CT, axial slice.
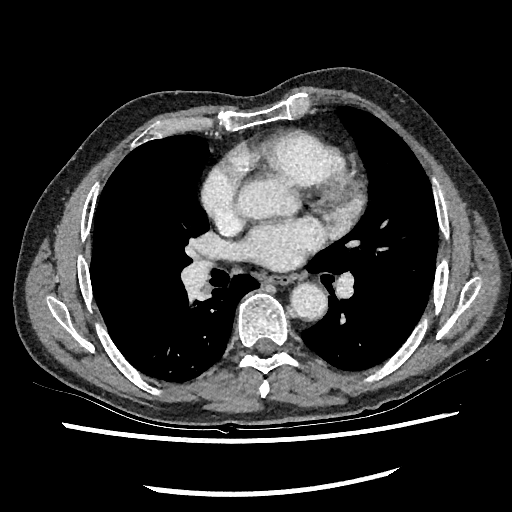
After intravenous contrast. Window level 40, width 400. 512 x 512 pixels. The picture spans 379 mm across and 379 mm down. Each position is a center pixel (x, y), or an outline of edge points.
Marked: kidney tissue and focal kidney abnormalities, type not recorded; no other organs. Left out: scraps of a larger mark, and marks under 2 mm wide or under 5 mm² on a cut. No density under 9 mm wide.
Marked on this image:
No kidney is on this slice, which lies roughly 14 cm above the level of the kidneys.